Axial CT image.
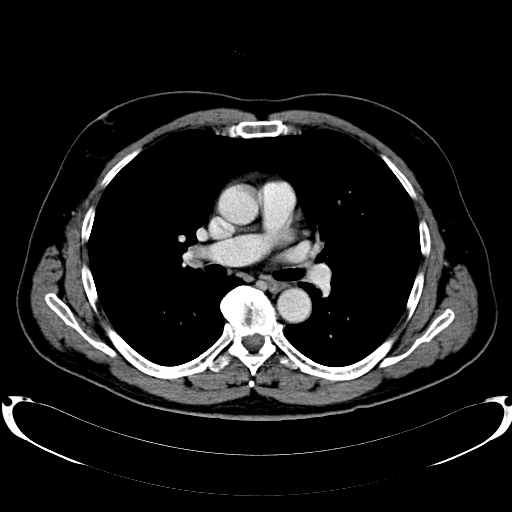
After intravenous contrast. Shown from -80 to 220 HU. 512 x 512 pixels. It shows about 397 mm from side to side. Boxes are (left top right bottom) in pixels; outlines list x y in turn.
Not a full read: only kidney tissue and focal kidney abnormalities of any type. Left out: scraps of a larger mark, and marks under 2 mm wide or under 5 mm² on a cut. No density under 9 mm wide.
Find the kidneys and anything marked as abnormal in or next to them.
The slice lies above the level of the kidneys, by roughly 16 cm; no kidney tissue is cut.